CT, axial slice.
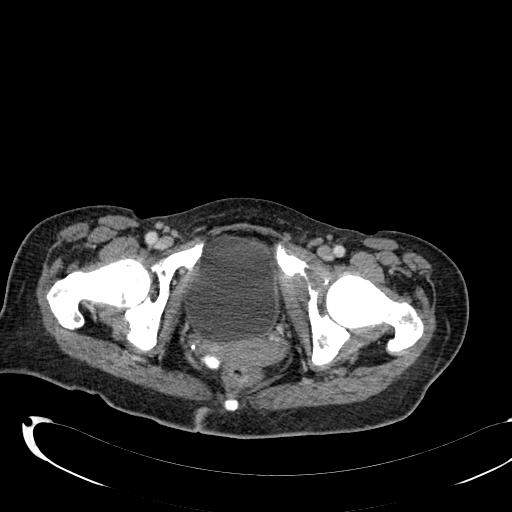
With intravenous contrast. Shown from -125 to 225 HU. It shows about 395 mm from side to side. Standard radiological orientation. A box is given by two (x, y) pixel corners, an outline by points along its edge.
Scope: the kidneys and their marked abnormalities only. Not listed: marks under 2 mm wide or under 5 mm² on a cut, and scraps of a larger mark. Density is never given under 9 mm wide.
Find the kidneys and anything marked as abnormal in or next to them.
No kidney is on this slice, which lies about 15 cm below the level of the kidneys.